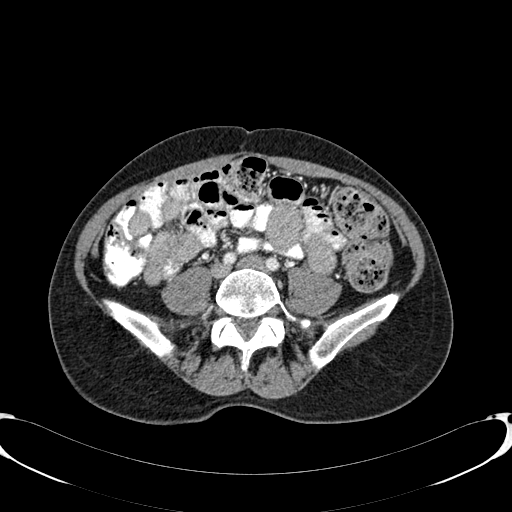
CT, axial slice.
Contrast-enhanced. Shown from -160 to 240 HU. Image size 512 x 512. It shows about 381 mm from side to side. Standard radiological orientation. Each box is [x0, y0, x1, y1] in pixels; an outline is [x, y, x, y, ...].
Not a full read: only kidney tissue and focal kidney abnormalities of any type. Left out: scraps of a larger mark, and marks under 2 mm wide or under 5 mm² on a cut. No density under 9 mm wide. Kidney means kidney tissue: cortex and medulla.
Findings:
This slice is about 5 cm below the level of the kidneys and shows no kidney.